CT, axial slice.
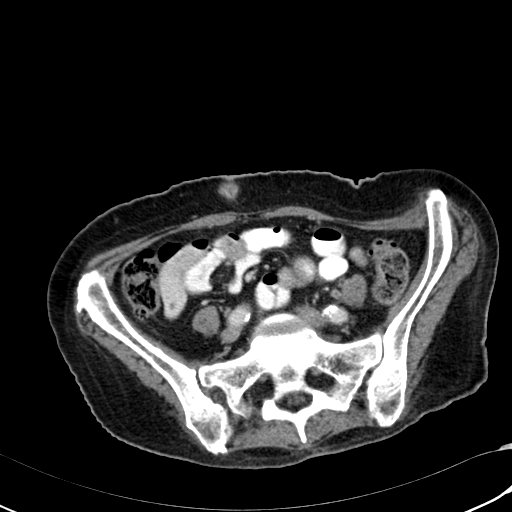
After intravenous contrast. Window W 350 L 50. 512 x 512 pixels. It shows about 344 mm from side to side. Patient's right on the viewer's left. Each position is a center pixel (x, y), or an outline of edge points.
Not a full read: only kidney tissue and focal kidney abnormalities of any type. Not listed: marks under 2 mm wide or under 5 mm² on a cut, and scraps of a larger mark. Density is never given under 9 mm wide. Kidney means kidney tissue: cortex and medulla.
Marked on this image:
No kidney is on this slice, which lies about 6 cm below the level of the kidneys.